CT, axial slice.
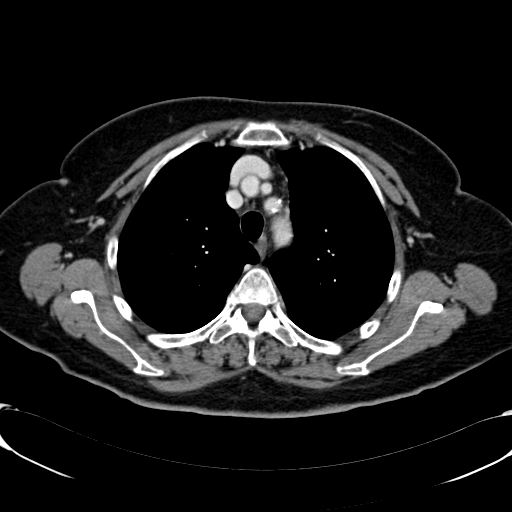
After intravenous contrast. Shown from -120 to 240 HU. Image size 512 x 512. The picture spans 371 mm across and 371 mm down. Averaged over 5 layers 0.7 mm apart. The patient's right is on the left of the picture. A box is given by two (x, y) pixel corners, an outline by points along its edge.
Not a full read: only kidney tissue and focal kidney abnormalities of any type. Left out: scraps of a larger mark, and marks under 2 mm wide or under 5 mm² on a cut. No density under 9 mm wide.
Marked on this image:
No kidney is on this slice, which lies about 18 cm above the level of the kidneys.